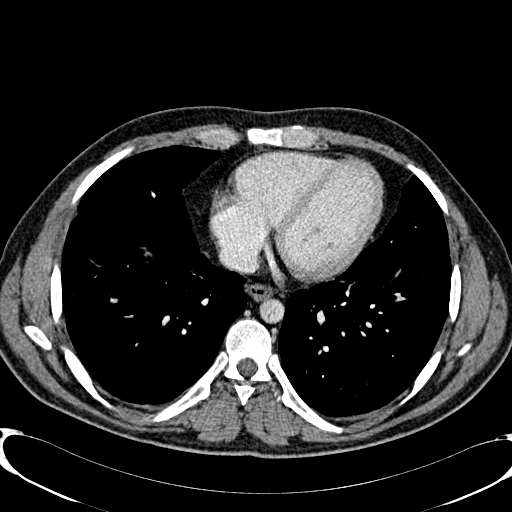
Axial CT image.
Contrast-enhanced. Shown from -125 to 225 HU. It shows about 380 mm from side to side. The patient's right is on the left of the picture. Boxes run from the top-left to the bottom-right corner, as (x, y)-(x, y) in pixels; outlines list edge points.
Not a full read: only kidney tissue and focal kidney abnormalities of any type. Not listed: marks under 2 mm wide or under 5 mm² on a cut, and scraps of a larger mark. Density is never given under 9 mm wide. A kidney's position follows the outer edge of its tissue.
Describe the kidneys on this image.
This slice is about 8 cm above the level of the kidneys and shows no kidney.